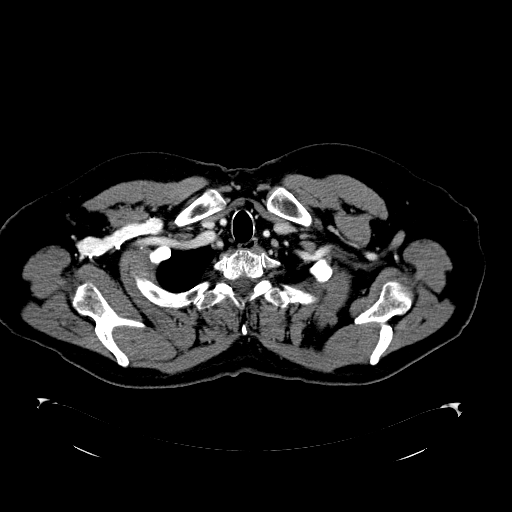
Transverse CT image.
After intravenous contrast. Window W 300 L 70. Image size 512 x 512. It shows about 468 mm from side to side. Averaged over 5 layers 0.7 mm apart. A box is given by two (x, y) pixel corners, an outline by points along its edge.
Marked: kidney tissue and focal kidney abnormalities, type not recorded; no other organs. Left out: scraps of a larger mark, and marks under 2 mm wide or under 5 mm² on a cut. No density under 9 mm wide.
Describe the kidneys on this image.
This slice is about 25 cm above the level of the kidneys and shows no kidney.